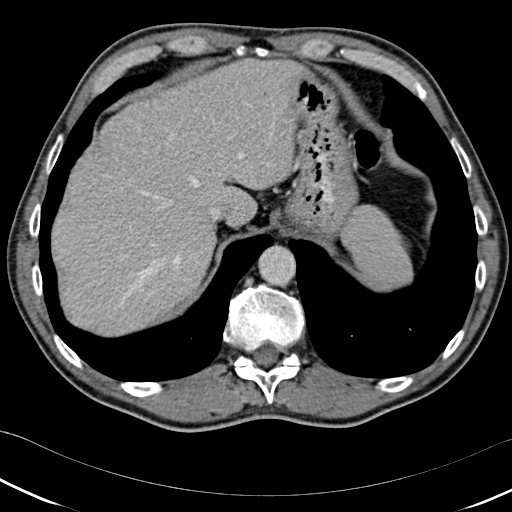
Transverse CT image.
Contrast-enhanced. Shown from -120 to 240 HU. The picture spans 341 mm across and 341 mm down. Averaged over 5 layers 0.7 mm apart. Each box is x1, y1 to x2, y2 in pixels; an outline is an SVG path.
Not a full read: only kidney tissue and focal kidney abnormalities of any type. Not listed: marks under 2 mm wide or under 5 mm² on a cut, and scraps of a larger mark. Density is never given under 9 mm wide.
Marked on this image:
No kidney is on this slice, which lies less than 3 cm above the level of the kidneys.